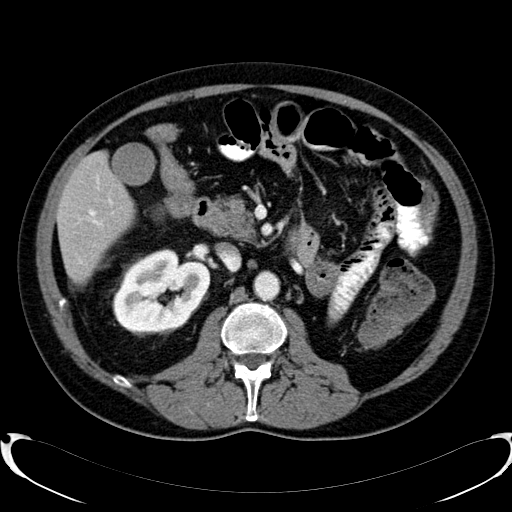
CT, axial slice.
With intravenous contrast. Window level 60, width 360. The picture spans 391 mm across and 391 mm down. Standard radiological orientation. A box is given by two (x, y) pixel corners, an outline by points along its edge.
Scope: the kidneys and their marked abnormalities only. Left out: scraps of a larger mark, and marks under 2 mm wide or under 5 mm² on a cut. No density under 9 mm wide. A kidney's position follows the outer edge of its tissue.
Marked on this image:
Right kidney (112, 248)-(212, 335). The left kidney is absent.